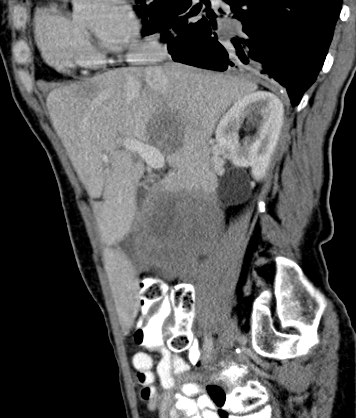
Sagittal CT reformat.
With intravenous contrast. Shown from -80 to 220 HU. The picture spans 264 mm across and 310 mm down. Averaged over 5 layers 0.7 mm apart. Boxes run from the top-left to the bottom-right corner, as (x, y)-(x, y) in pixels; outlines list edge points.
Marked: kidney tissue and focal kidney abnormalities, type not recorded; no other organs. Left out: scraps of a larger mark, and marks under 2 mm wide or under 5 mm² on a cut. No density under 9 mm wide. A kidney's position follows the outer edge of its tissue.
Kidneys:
The right renal parenchyma is at (214, 88)-(287, 183).
The right kidney shows no marked focal lesion here.